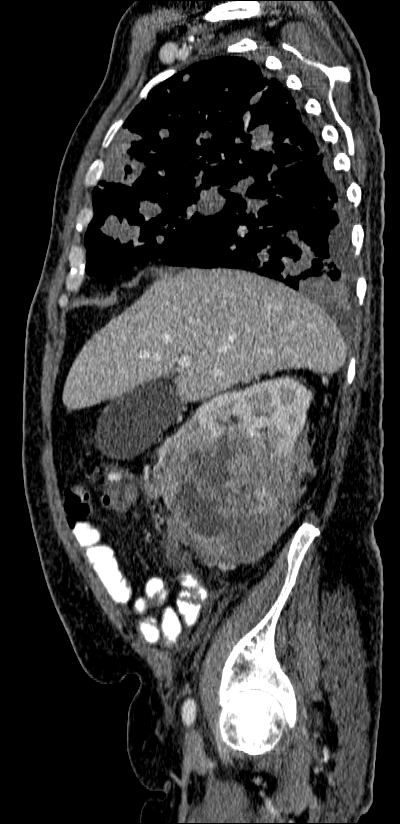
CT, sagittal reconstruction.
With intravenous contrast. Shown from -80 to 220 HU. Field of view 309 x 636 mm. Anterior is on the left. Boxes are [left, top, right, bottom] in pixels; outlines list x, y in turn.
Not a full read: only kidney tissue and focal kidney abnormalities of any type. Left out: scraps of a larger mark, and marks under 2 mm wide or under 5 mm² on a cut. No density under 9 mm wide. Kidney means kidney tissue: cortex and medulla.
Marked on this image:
Right kidney tissue: outline [282, 375, 288, 375, 294, 379, 297, 379, 312, 393, 312, 399, 306, 413, 306, 420, 303, 430, 298, 435, 299, 437, 300, 437, 302, 434, 306, 434, 306, 440, 296, 443, 293, 449, 293, 455, 267, 455, 269, 450, 268, 447, 272, 446, 271, 444, 266, 444, 262, 440, 268, 438, 270, 435, 267, 432, 266, 432, 261, 438, 261, 434, 259, 432, 252, 432, 250, 430, 242, 430, 240, 428, 226, 428, 224, 426, 220, 426, 216, 424, 214, 420, 224, 420, 223, 422, 226, 424, 237, 424, 238, 423, 236, 420, 232, 418, 222, 419, 217, 414, 206, 414, 199, 419, 200, 422, 190, 424, 188, 428, 182, 432, 178, 434, 174, 433, 174, 430, 186, 423, 205, 402, 214, 397, 221, 395, 226, 391, 240, 391, 245, 387, 252, 385, 253, 383, 258, 383, 266, 379, 278, 379].
[{"finding": "focal abnormality", "kidney": "right", "size": "136 mm", "density": "mean about 45 HU, lower than the kidney tissue beside it (about 85 HU)", "location": "outline [195, 422, 216, 422, 228, 428, 242, 428, 244, 430, 261, 432, 260, 436, 264, 438, 263, 440, 266, 443, 272, 444, 272, 447, 268, 449, 268, 455, 291, 455, 293, 453, 292, 449, 296, 444, 296, 441, 305, 440, 305, 442, 309, 444, 308, 446, 311, 450, 309, 458, 313, 461, 313, 465, 301, 472, 300, 477, 302, 480, 298, 484, 299, 490, 297, 491, 302, 494, 302, 499, 300, 501, 303, 507, 294, 509, 297, 509, 300, 515, 295, 517, 293, 519, 293, 523, 290, 523, 287, 526, 286, 530, 280, 534, 279, 538, 275, 542, 276, 544, 270, 548, 271, 550, 267, 554, 264, 554, 260, 560, 256, 560, 253, 564, 233, 564, 231, 566, 226, 564, 209, 564, 207, 562, 202, 562, 202, 559, 198, 556, 193, 556, 191, 554, 182, 554, 191, 551, 188, 550, 189, 548, 186, 544, 175, 544, 173, 548, 166, 548, 162, 543, 164, 542, 159, 538, 158, 533, 160, 533, 164, 529, 164, 526, 161, 523, 162, 521, 160, 519, 161, 509, 158, 506, 160, 506, 164, 502, 160, 496, 145, 496, 143, 486, 148, 483, 148, 480, 150, 478, 157, 477, 156, 465, 158, 462, 153, 460, 160, 448, 159, 445, 165, 442, 164, 440, 167, 438, 167, 436, 176, 434, 186, 428, 188, 424, 193, 424]"},
{"finding": "focal abnormality", "kidney": "right", "size": "24 mm", "location": "[197, 413, 230, 421]"}]